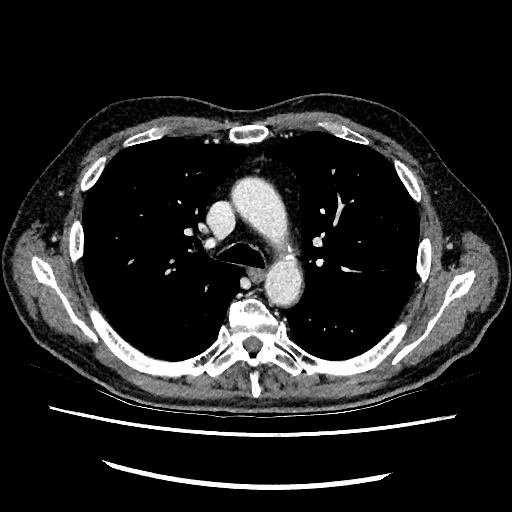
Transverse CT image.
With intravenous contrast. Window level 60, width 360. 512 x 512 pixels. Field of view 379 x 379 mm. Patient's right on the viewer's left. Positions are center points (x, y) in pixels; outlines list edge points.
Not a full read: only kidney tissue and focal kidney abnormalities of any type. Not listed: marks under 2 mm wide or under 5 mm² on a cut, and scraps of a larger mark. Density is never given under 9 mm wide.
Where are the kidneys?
This slice is roughly 19 cm above the level of the kidneys and shows no kidney.
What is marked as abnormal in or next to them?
None.